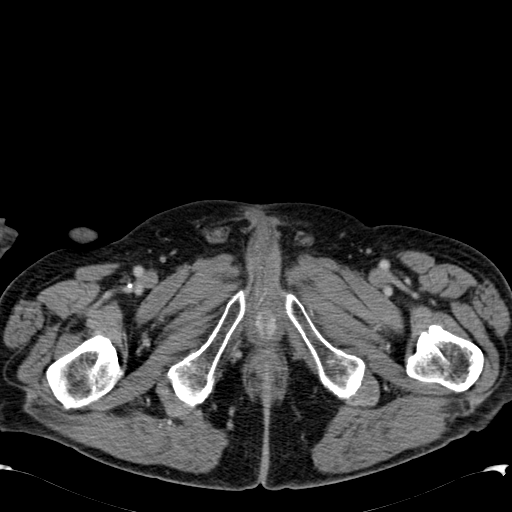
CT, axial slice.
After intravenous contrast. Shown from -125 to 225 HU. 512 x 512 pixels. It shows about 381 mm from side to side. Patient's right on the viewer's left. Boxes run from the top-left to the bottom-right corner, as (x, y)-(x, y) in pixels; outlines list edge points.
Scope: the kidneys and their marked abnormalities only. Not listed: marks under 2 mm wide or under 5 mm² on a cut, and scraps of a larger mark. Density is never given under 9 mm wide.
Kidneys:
This slice is about 24 cm below the level of the kidneys and shows no kidney.